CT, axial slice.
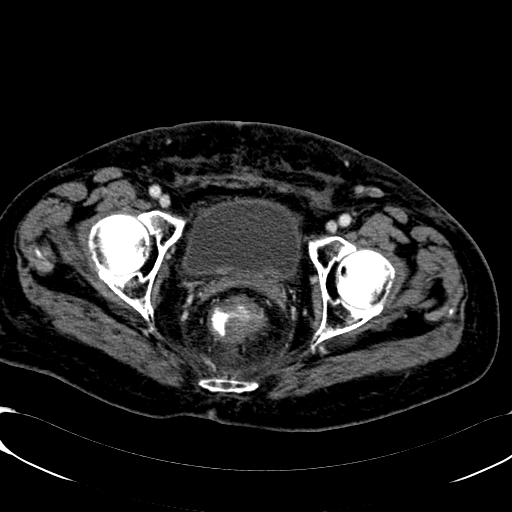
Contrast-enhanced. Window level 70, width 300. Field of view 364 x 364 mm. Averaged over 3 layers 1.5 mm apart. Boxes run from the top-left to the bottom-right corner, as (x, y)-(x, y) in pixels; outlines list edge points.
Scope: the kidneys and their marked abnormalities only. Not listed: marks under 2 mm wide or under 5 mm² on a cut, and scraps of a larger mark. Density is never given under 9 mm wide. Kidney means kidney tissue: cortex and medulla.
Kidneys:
This slice is roughly 15 cm below the level of the kidneys and shows no kidney.